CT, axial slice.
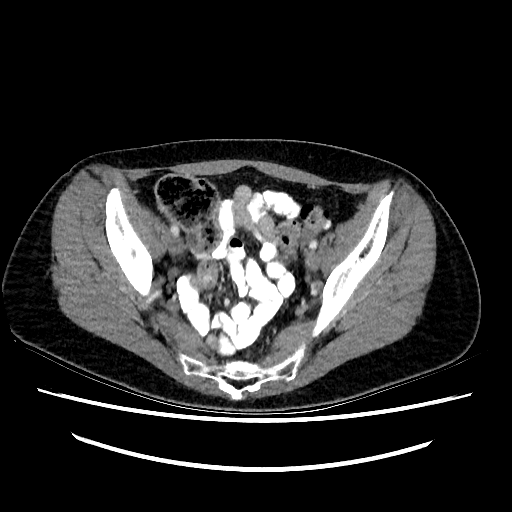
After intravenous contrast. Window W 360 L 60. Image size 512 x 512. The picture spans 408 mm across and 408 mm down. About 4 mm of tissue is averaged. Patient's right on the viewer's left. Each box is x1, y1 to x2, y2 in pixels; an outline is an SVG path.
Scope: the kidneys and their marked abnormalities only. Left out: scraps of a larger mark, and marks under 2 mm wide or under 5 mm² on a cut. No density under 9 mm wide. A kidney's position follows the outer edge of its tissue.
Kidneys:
The slice lies below the level of the kidneys, by about 13 cm; no kidney tissue is cut.